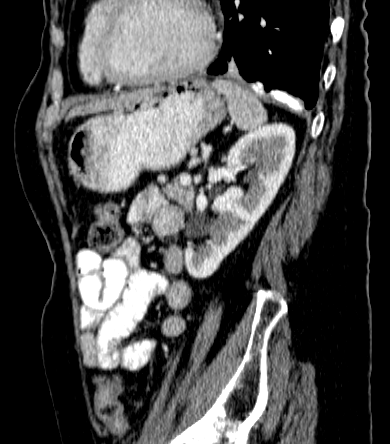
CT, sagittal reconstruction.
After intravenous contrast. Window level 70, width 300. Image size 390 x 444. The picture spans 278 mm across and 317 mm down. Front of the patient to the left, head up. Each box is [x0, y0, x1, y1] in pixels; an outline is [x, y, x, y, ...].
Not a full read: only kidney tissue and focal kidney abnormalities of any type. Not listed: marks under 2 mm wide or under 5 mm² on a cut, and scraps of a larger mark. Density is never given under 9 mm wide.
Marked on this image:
Left kidney tissue: outline [275, 124, 284, 124, 286, 126, 289, 126, 295, 133, 295, 155, 293, 157, 292, 166, 289, 169, 286, 179, 276, 193, 276, 196, 271, 204, 265, 213, 259, 218, 250, 233, 234, 250, 232, 250, 224, 258, 216, 271, 207, 278, 193, 278, 188, 274, 185, 265, 185, 251, 192, 246, 202, 246, 209, 239, 217, 218, 217, 214, 215, 210, 215, 202, 217, 198, 223, 192, 226, 191, 228, 187, 239, 187, 246, 191, 250, 186, 252, 177, 256, 175, 250, 166, 224, 166, 231, 148, 240, 139, 245, 135, 248, 135, 252, 131, 257, 130, 262, 126, 273, 126].
No lesion is recorded in the left kidney on this cut.